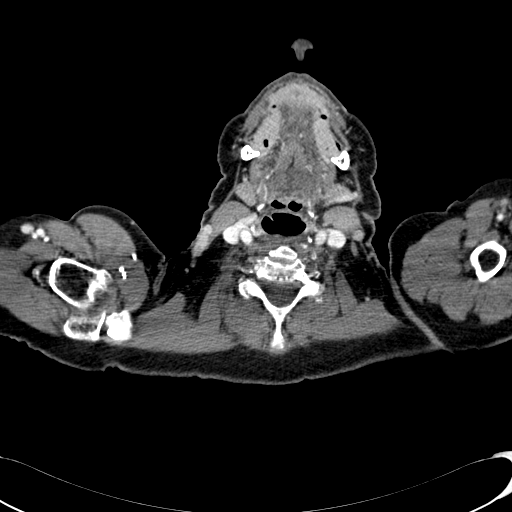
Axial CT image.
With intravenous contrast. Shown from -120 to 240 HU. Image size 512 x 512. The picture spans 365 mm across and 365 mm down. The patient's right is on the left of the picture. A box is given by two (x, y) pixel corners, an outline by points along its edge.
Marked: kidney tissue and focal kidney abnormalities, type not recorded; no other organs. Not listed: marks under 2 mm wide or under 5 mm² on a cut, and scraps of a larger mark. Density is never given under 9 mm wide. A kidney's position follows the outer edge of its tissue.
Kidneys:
This slice is about 27 cm above the level of the kidneys and shows no kidney.